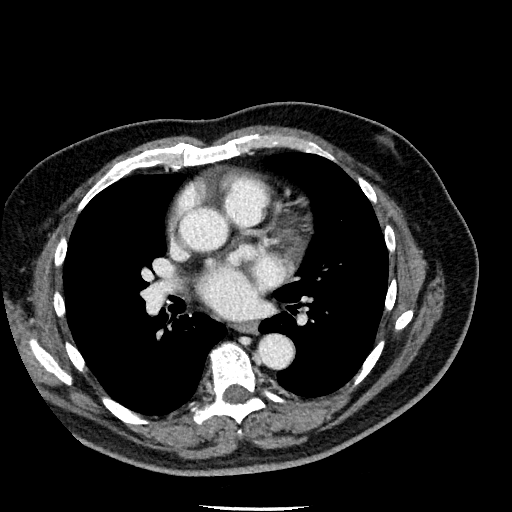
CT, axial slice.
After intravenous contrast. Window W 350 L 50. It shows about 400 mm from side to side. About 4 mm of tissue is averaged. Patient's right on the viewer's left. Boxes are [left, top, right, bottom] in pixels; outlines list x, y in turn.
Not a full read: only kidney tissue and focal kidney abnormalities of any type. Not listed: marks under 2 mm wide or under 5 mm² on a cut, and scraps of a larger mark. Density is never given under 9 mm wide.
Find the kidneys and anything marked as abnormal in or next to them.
This slice is about 10 cm above the level of the kidney and shows no kidney.